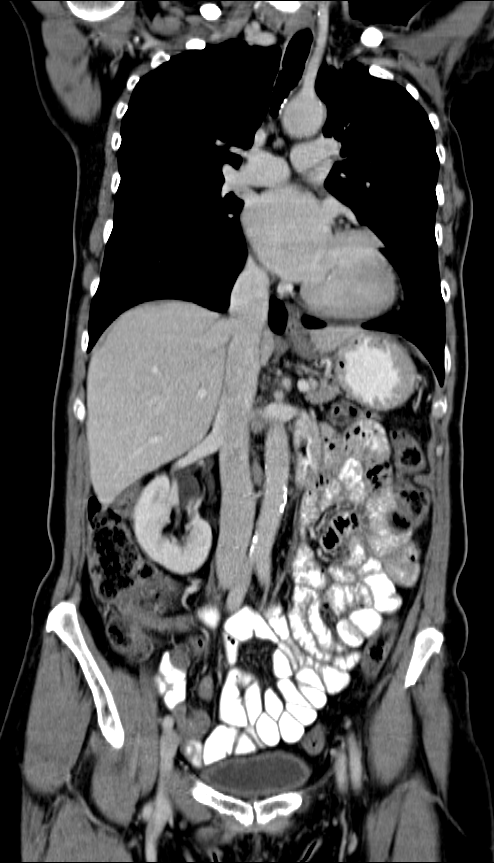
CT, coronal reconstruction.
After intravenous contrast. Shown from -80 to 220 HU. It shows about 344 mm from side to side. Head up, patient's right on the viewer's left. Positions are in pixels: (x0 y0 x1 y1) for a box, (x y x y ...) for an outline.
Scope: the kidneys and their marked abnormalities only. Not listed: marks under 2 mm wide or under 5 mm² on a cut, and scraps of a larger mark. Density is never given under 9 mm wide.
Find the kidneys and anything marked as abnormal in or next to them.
Right kidney (131 472 213 575). No left kidney on this image.
The right kidney shows no marked focal lesion here.